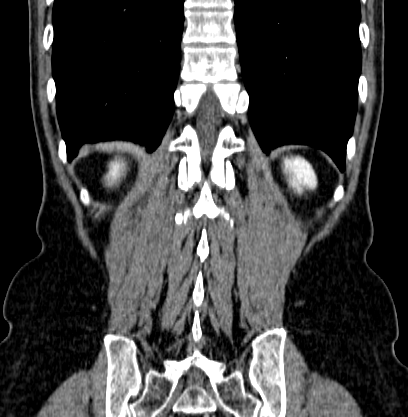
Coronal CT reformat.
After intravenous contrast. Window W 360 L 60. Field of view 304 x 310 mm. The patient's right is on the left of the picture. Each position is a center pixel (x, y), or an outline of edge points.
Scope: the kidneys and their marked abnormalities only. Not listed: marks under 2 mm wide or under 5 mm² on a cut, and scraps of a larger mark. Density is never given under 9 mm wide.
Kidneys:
Right kidney tissue: outline (119, 156) (125, 159) (127, 165) (127, 172) (126, 176) (120, 182) (114, 186) (111, 186) (109, 184) (106, 184) (103, 179) (107, 170) (107, 165) (110, 162) (111, 159). Left kidney tissue: outline (286, 155) (300, 155) (310, 163) (317, 175) (318, 183) (316, 189) (313, 191) (305, 191) (299, 193) (294, 191) (290, 187) (287, 181) (287, 176) (283, 171) (283, 158).
No lesion is recorded in either kidney on this cut.